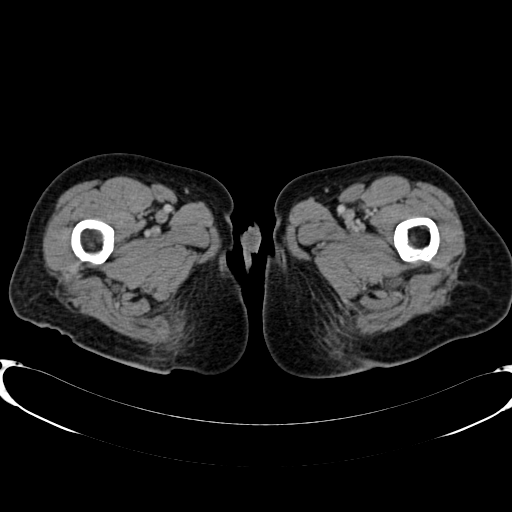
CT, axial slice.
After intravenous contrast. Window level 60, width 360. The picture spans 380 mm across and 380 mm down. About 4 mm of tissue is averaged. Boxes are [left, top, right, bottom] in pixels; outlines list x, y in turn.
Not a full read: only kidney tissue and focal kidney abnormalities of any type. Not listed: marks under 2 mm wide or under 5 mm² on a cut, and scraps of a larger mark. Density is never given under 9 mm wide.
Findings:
This slice is roughly 24 cm below the level of the kidneys and shows no kidney.